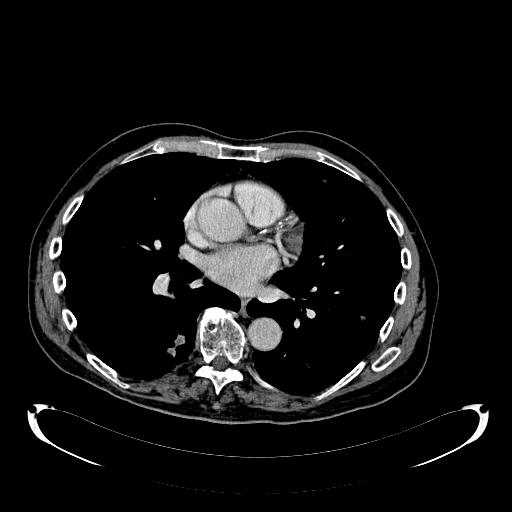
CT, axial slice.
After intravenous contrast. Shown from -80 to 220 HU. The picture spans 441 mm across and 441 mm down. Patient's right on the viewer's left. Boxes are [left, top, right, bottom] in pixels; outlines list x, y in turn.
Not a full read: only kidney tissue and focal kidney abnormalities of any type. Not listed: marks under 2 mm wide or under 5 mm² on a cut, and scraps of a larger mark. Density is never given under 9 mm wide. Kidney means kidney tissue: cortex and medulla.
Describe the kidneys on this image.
The slice lies above the level of the kidneys, by roughly 11 cm; no kidney tissue is cut.